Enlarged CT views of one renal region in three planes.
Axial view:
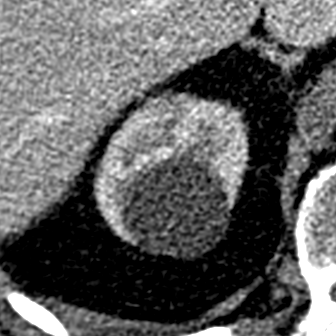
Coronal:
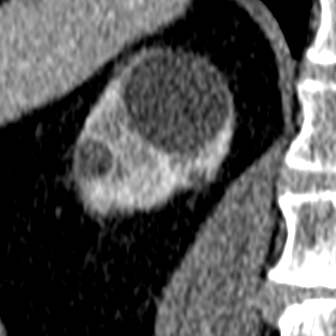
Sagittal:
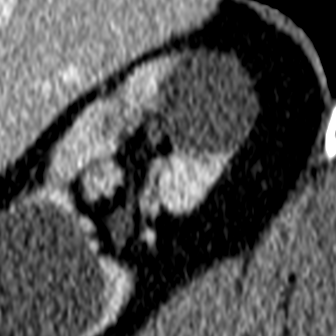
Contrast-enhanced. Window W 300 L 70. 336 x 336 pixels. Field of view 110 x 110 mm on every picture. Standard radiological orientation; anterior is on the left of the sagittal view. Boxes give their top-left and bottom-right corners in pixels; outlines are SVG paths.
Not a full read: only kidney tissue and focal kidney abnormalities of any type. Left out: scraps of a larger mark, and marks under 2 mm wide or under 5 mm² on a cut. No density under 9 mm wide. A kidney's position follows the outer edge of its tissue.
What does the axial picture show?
Right kidney tissue: outline M163 97L210 99L220 104L233 106L237 110L244 131V141L246 143L244 170L241 175L239 187L232 200H228L225 194V185L222 177L209 166L185 154H181L143 173L136 178L127 189L120 206L122 224L131 239L126 241L113 228L98 205L96 199V171L101 159L105 155L110 138L120 126L140 106Z, at the level of its upper third.
- Abnormality of the right kidney, posterior part, 3.6 x 3.4 cm, outline M180 154H186L210 166L222 176L225 184L227 202L230 207V223L222 240L213 249L200 257H171L167 254L152 252L139 247L132 242L120 218L122 198L132 181L142 173Z; average density 5 HU, close to water in density.
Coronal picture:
Right kidney tissue: outline M111 78H114L117 83V90L122 106L129 115L127 122L129 128L141 137V141L144 144L163 154L171 155L179 162H188L194 159L198 156L201 149L217 140L222 134L225 118L230 117L231 122L228 144L219 169L211 176L202 172L194 173L189 179L190 185L175 192L168 200L156 208L141 210L129 217L122 216L116 212L103 215L92 203L87 193L73 180V175L77 174L83 181H97L109 174L113 155L108 145L102 140L83 138L92 113L108 87Z.
1.5 x 1.4 cm abnormality of the right kidney, lateral part, at x1=70 y1=137 x2=115 y2=184.
The right kidney has an abnormality of 4.2 x 3.5 cm, medial part, outline M149 48H165L173 53H193L198 57L208 58L222 73L230 106L223 125L222 135L218 140L202 149L198 157L189 162L175 161L170 155L162 154L151 149L143 144L141 138L130 130L127 125L129 116L122 107L117 91V84L114 77L115 63L123 53H141Z.
The right kidney has an abnormality of 0.6 x 0.4 cm, medial part, at x1=186 y1=170 x2=208 y2=184.
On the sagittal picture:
Right kidney tissue: in three parts, outline M165 57L174 58L175 62L164 74L159 83L157 110L166 114L165 124L173 128V134L169 135L150 122H138L129 137L109 155L99 162L75 172L71 179L73 185V201L76 208L75 216L54 204L42 201H28L25 197L30 192L44 187L52 180V167L59 147L64 138L74 129L85 109L115 88L139 67L147 66L152 62H158Z, outline M99 260L124 276L126 284L125 302L123 306L98 332L93 335H82L90 329L101 309V275L99 272Z and outline M177 146H182L188 150V154L184 155L183 157L189 158L196 163L206 162L212 154H224L232 151L234 153L213 187L197 207L189 214L177 216L168 212L156 192V175L159 165L169 152Z (partly outside the picture).
- Abnormality of the right kidney, outline M21 201H45L56 204L71 213L79 220L83 227L94 234V240L89 243V245L97 257L101 273L102 308L90 330L82 335H0V213L11 205Z; cut off by the picture's edge.
- 3.7 x 3.4 cm abnormality of the right kidney, posterior upper third, outline M175 53H226L230 57L240 60L249 76L259 111L250 138L239 148L228 154H214L206 163H193L182 157L190 152L174 143L172 139L173 129L164 125L166 115L158 112L156 107L158 83L163 74L173 64L175 60L173 54Z.
Axial x1=118 y1=152 x2=232 y2=259, coronal x1=112 y1=46 x2=232 y2=164 and sagittal x1=154 y1=51 x2=261 y2=165 show the same abnormality: right kidney, posterior upper third, 38 x 34 x 37 mm (transverse x AP x craniocaudal).